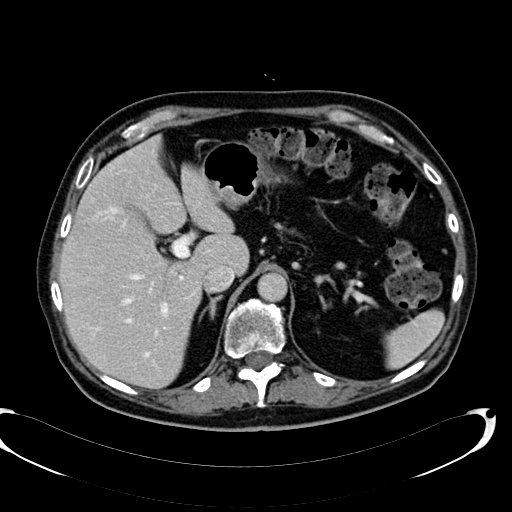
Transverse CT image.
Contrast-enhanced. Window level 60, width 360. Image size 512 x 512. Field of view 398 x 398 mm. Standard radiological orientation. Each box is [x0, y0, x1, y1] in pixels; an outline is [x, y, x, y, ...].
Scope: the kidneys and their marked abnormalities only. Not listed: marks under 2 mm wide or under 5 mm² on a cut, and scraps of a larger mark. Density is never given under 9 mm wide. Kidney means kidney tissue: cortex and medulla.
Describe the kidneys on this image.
This slice is less than 3 cm above the level of the kidneys and shows no kidney.